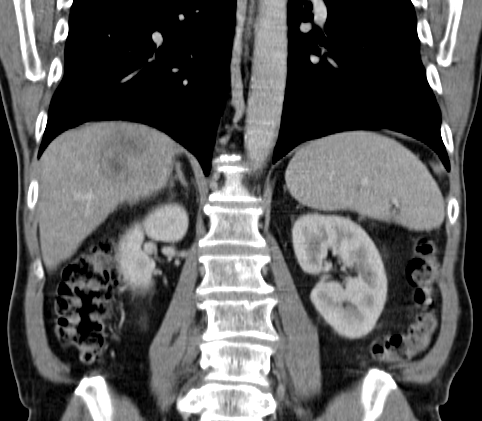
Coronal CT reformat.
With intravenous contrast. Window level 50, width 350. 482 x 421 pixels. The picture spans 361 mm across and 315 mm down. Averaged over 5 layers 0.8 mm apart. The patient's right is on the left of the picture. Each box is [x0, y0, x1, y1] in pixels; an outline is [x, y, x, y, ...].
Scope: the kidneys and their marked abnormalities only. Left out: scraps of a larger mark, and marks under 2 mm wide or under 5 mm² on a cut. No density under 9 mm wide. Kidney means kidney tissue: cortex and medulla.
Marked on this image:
The right renal parenchyma is at [118, 203, 190, 291]. Left kidney [290, 211, 389, 340].
No focal abnormality is marked in either kidney on this image.